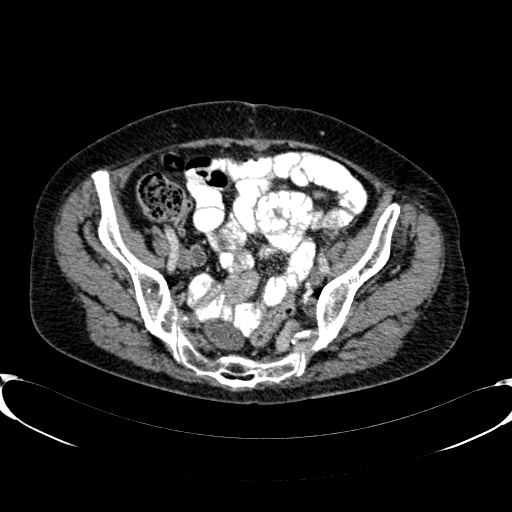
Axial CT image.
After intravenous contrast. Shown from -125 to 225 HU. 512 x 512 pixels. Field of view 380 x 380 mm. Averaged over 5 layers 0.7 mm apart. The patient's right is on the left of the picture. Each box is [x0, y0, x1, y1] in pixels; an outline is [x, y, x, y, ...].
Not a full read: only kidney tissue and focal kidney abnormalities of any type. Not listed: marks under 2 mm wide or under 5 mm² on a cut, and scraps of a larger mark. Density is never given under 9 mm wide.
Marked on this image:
No kidney is on this slice, which lies roughly 6 cm below the level of the kidney.